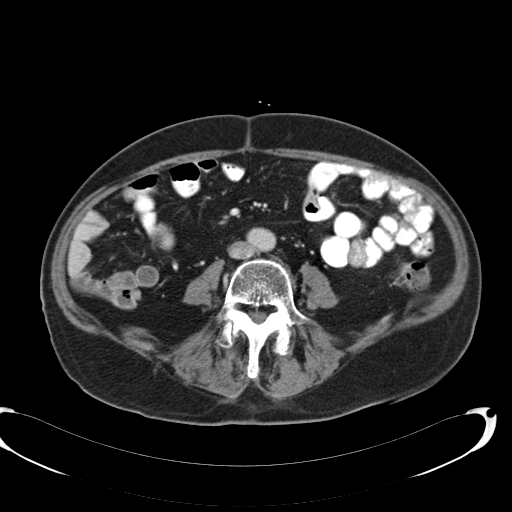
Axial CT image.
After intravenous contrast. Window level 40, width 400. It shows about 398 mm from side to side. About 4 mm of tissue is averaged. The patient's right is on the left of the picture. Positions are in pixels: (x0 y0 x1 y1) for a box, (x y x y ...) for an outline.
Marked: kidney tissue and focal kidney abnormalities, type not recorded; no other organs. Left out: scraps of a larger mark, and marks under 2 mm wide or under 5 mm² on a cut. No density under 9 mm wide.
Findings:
The slice lies below the level of the kidneys, by roughly 3 cm; no kidney tissue is cut.